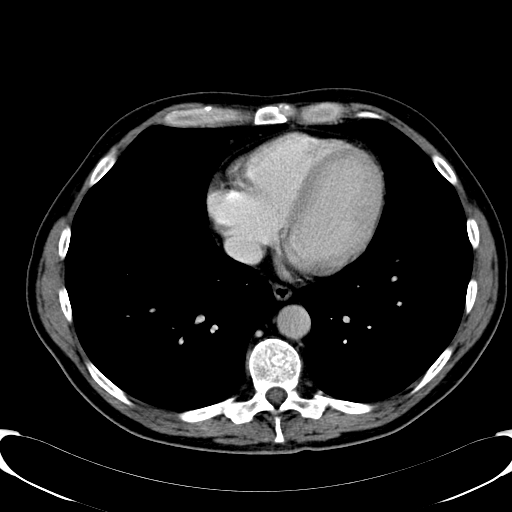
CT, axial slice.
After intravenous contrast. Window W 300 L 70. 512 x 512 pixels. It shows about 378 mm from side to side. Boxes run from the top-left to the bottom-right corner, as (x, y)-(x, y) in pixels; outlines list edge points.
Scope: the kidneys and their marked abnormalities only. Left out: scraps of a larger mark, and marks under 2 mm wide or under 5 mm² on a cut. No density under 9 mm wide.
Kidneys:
No kidney is on this slice, which lies about 9 cm above the level of the kidney.